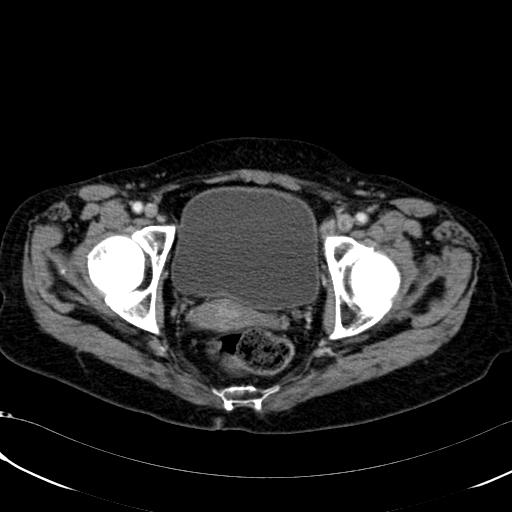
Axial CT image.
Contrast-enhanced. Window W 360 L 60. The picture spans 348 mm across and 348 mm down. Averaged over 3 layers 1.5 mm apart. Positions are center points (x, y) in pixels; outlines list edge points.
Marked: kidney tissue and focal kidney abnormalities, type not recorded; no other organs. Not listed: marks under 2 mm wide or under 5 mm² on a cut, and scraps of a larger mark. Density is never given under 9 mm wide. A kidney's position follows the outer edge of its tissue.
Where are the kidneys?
This slice is roughly 15 cm below the level of the kidneys and shows no kidney.
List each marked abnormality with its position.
None.